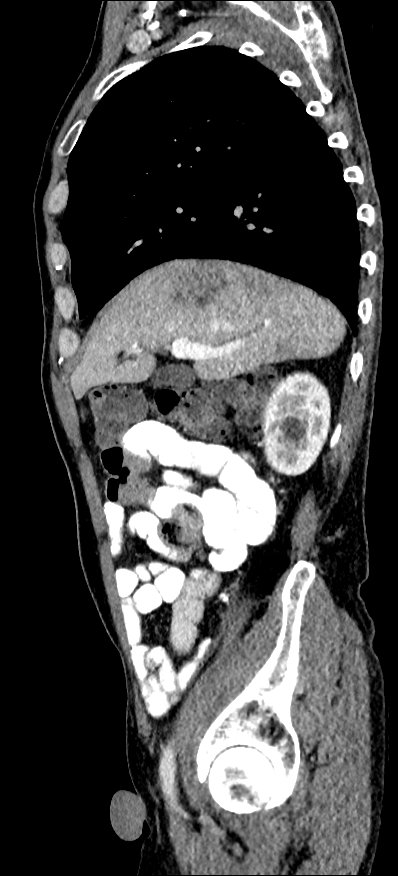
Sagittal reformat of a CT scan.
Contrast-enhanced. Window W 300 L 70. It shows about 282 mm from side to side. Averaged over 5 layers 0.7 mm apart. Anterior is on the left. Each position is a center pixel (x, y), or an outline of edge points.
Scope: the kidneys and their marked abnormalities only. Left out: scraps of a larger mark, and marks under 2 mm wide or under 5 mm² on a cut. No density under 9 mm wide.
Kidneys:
Right kidney tissue: outline (295, 373) (311, 374) (319, 380) (327, 389) (330, 398) (330, 427) (320, 453) (310, 468) (302, 474) (285, 475) (279, 473) (274, 469) (268, 461) (264, 434) (264, 420) (267, 401) (272, 394) (273, 390) (282, 380).
- 23 x 20 mm focal abnormality of the right kidney, at center (293, 429); average density 25 HU, hypodense to the adjacent parenchyma (130 HU).